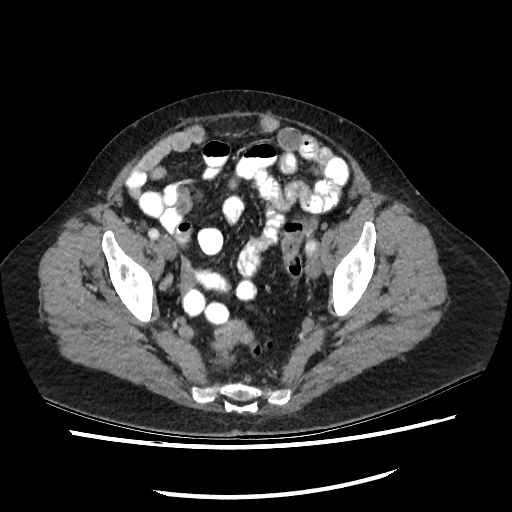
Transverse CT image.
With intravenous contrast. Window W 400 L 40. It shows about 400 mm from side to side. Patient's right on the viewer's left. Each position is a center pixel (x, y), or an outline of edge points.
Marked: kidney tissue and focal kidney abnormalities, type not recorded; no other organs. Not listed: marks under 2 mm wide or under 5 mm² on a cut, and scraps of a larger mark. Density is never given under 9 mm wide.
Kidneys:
The slice lies below the level of the kidneys, by about 9 cm; no kidney tissue is cut.